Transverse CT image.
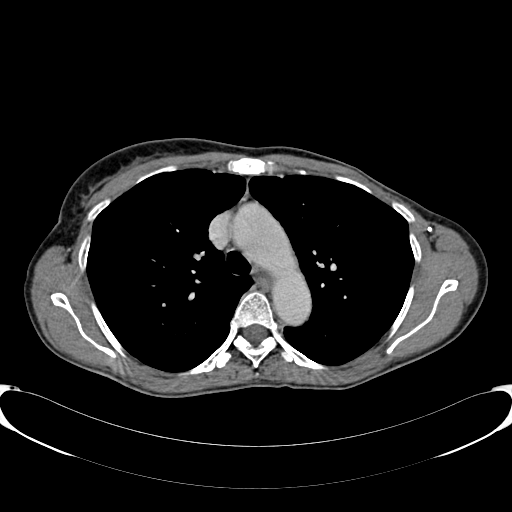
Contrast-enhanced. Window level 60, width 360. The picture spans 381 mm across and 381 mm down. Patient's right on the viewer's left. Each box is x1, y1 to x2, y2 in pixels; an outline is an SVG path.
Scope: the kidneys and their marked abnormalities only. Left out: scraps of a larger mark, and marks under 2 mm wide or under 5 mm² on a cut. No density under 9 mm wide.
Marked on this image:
No kidney is on this slice, which lies about 16 cm above the level of the kidneys.